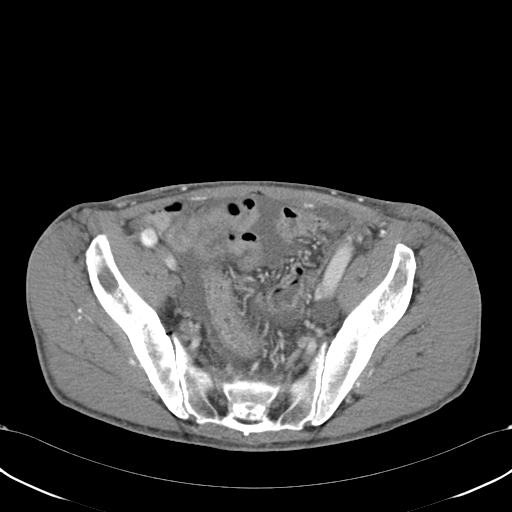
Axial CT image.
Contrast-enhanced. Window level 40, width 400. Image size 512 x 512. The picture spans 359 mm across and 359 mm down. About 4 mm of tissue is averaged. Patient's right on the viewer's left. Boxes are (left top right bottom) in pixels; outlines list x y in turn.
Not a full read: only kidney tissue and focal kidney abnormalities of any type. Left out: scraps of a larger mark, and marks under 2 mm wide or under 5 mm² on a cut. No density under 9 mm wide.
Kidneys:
This slice is about 9 cm below the level of the kidney and shows no kidney.